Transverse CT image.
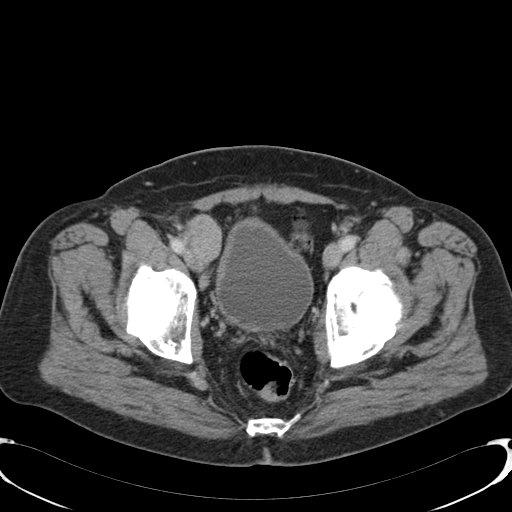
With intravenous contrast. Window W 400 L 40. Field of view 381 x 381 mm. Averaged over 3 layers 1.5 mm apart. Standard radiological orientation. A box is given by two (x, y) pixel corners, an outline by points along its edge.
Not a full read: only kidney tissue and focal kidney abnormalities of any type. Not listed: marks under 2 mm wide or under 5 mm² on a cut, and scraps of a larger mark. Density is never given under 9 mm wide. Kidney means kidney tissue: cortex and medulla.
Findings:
This slice is roughly 16 cm below the level of the kidneys and shows no kidney.